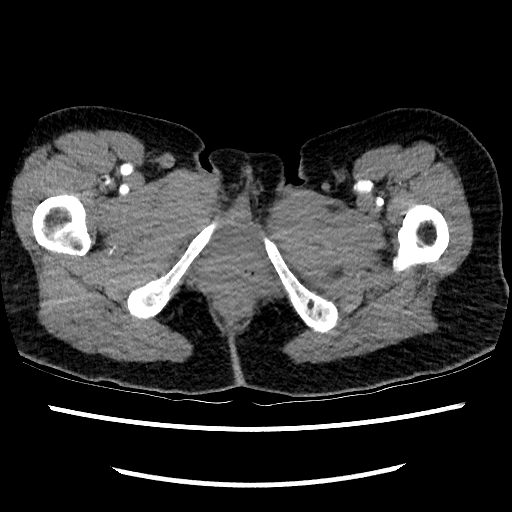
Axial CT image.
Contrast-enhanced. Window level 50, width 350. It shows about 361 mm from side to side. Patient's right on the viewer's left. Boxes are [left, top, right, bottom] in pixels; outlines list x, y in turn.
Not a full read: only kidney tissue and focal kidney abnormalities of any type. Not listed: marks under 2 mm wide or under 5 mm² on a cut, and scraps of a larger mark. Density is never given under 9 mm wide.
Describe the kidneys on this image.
No kidney is on this slice, which lies about 19 cm below the level of the kidneys.